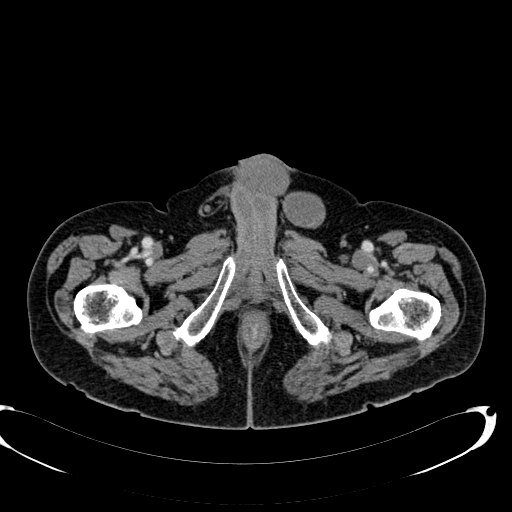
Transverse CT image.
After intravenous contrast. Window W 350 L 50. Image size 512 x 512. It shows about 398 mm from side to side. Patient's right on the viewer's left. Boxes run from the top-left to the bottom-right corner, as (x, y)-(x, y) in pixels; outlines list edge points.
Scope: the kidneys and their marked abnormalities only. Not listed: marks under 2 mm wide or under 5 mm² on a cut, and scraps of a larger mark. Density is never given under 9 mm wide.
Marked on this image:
No kidney is on this slice, which lies roughly 25 cm below the level of the kidneys.